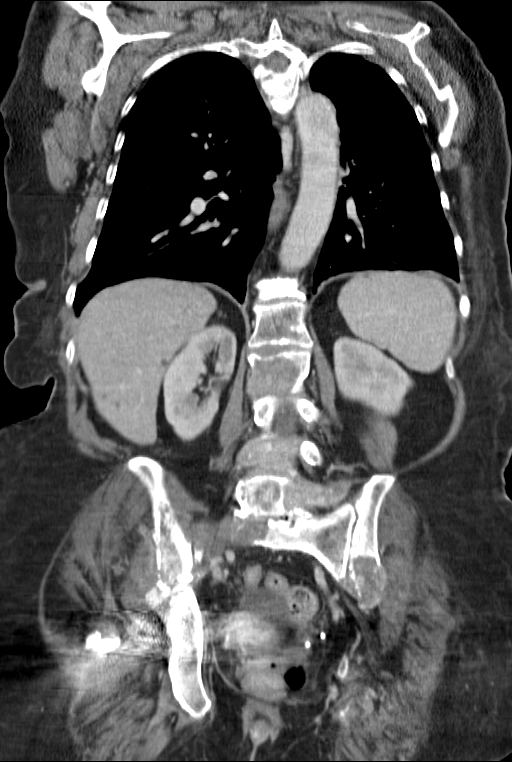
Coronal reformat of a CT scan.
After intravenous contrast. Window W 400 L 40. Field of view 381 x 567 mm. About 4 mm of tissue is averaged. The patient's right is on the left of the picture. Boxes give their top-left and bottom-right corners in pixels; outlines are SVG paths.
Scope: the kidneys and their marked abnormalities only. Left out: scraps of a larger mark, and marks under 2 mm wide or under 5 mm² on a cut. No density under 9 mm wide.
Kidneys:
Right kidney tissue: x1=161 y1=323 x2=239 y2=443. Left kidney tissue: x1=332 y1=335 x2=414 y2=417.
No focal abnormality is recorded in either kidney on this cut.